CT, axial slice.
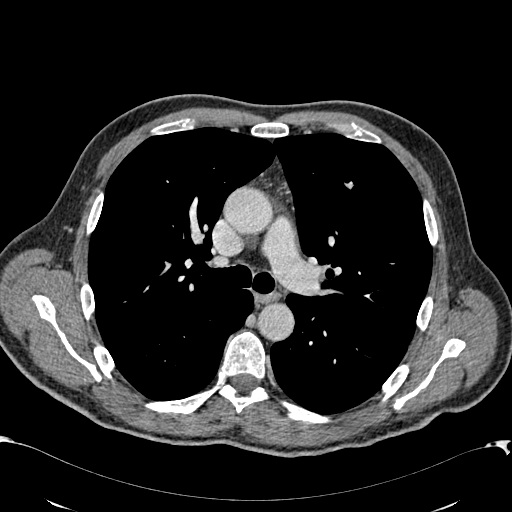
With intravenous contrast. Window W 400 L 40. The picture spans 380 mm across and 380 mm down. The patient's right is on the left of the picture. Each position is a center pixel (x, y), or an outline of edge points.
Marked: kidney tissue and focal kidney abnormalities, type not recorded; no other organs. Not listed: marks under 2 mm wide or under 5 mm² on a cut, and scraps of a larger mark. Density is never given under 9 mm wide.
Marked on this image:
The slice lies above the level of the kidneys, by roughly 15 cm; no kidney tissue is cut.